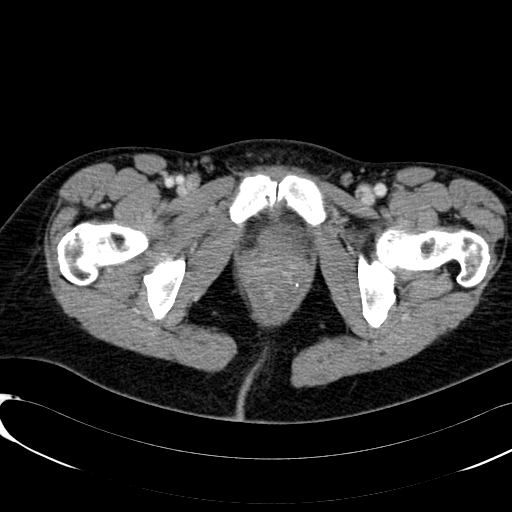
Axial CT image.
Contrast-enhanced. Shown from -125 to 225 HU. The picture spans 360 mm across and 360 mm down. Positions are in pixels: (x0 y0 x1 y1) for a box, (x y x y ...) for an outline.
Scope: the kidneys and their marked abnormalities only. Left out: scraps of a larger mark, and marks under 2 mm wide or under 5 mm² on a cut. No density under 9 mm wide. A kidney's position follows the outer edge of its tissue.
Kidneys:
The slice lies below the level of the kidneys, by roughly 18 cm; no kidney tissue is cut.